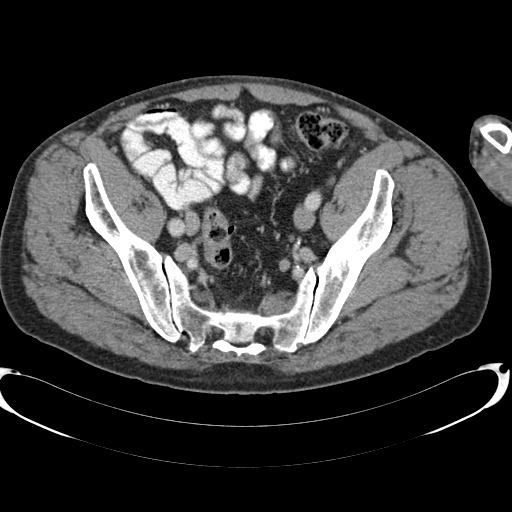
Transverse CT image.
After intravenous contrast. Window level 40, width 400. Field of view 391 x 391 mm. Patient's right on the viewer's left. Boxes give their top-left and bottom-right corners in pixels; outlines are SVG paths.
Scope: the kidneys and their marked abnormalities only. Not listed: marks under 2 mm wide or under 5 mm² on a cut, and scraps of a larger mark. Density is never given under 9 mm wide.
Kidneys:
This slice is roughly 11 cm below the level of the kidneys and shows no kidney.